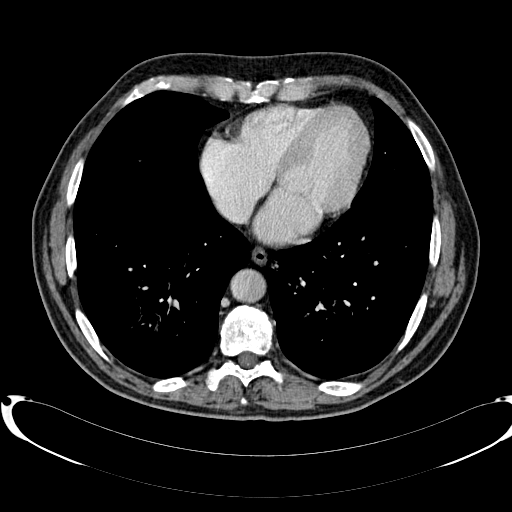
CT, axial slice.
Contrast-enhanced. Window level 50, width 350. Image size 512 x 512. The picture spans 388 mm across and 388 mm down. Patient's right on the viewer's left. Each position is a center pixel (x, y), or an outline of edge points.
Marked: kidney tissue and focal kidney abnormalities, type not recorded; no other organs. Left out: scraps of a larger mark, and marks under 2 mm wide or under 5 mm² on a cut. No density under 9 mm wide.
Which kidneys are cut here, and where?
This slice is roughly 11 cm above the level of the kidneys and shows no kidney.
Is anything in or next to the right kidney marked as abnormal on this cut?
No.
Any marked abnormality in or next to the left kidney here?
No.